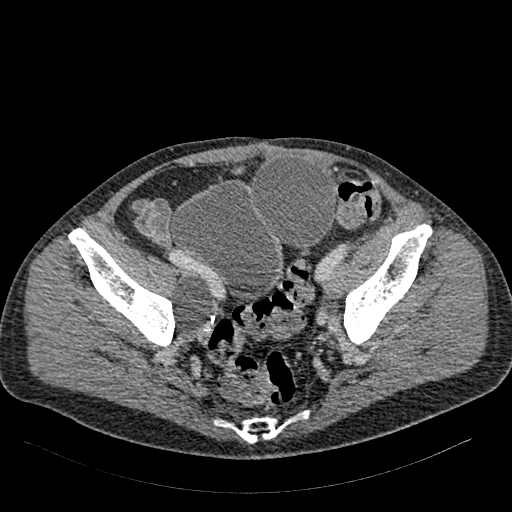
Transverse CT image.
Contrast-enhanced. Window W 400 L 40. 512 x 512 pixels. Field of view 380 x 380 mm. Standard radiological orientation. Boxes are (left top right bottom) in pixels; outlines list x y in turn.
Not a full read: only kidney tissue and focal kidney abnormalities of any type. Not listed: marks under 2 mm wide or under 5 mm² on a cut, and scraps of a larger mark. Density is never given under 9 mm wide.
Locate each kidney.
This slice is about 11 cm below the level of the kidneys and shows no kidney.
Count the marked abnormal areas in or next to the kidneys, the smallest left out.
None.